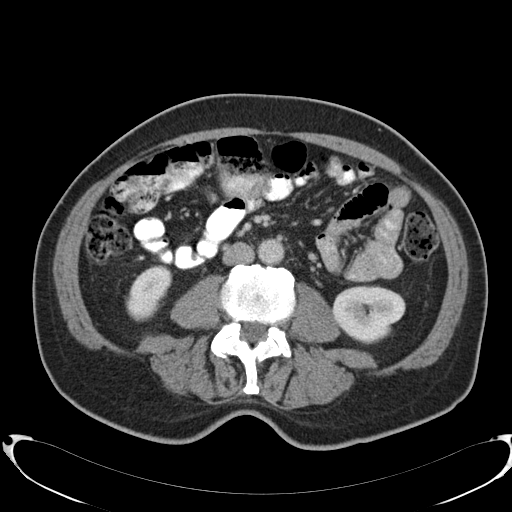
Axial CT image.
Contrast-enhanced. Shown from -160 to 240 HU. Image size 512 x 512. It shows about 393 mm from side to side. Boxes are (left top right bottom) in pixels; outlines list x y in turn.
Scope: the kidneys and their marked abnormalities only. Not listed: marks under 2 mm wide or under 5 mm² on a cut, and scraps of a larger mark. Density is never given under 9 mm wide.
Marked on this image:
Right kidney (127 265 174 321); the slice crosses its lower pole. Left kidney (332 285 407 345), at the level of its lower pole.
No focal abnormality is recorded in either kidney on this cut.